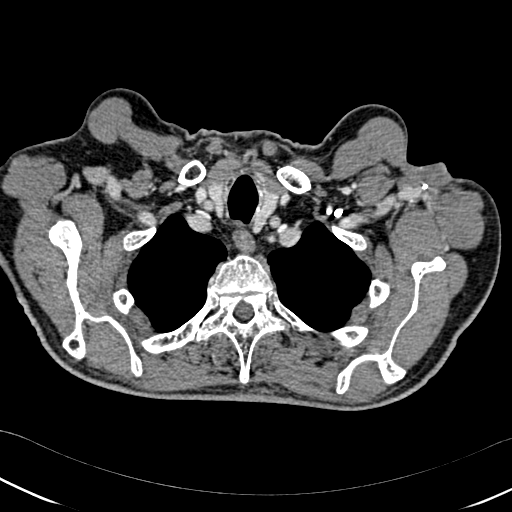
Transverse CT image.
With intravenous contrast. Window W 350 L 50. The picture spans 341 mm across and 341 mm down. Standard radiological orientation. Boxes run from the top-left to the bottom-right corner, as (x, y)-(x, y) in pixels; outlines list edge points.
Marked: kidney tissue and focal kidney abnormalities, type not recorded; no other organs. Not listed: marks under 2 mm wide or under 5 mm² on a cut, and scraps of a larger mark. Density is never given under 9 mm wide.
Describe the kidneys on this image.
This slice is about 23 cm above the level of the kidneys and shows no kidney.